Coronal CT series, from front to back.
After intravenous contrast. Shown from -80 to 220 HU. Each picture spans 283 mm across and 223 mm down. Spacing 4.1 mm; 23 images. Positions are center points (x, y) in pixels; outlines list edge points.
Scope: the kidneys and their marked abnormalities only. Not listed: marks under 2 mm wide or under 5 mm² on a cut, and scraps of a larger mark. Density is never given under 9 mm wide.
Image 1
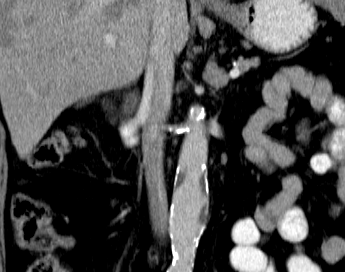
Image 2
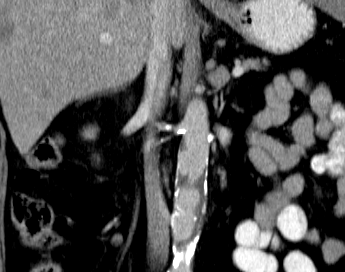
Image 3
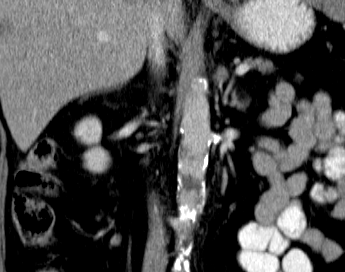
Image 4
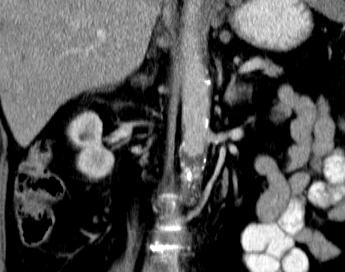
The right kidney comes into view on image 2. On image 2, right kidney center (89, 133). The right kidney has a focal abnormality of 7 by 5 mm, anterior interpolar region, seen on image 4, center (83, 138).
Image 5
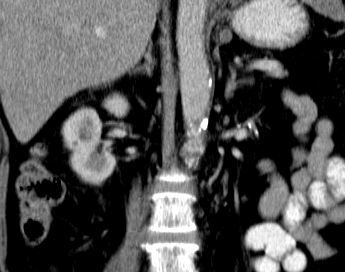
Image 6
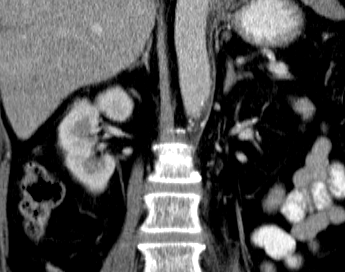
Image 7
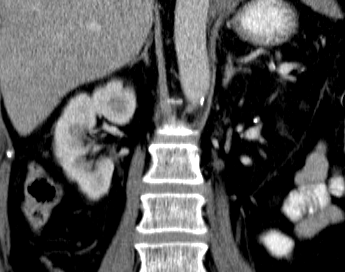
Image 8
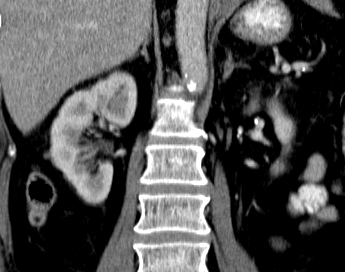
The left kidney comes into view on image 8. Image 6: right kidney center (96, 141). Focal abnormality of the right kidney, on image 5 at center (75, 142); smaller than 5 mm in this plane.
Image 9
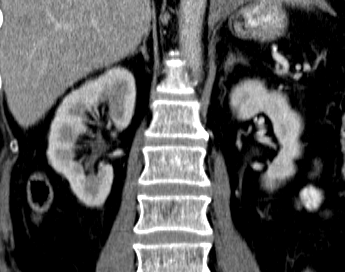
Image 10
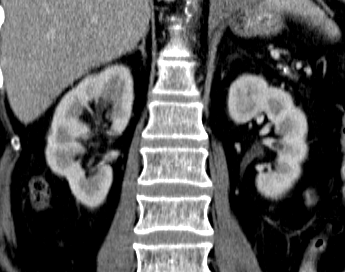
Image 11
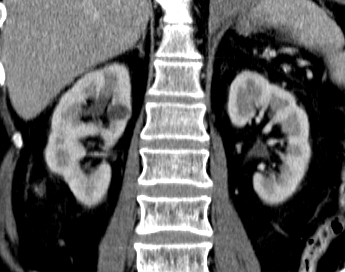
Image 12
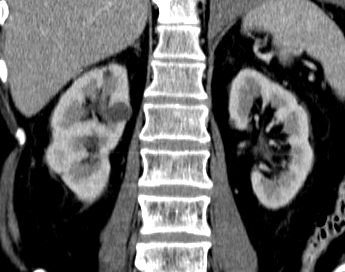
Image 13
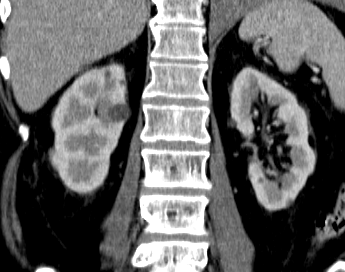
On image 10, right kidney center (89, 136) and left kidney center (267, 137). 9 by 7 mm focal abnormality of the right kidney, upper pole, seen from image 12 to 13; on image 12 it is at center (107, 74). Focal abnormality of the left kidney, medial part, at the junction of the interpolar region and upper pole, 8 by 6 mm, on images 12 to 13, widest on image 13 at center (232, 123). Another focal abnormality on the right continues beyond image 13. Another focal abnormality on the left continues beyond image 13.
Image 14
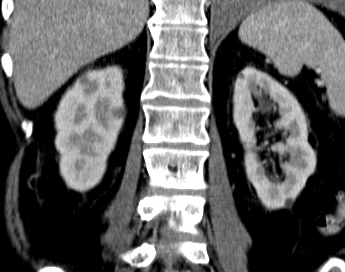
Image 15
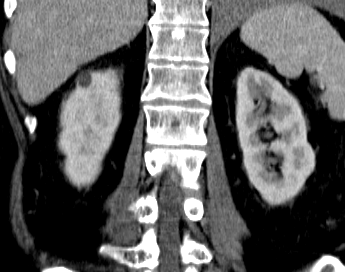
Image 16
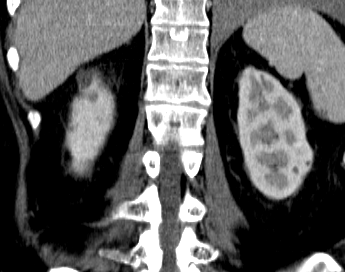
On image 15, right kidney outline (91, 71) (113, 71) (116, 76) (118, 84) (118, 94) (121, 102) (121, 113) (120, 122) (117, 126) (111, 144) (105, 153) (100, 165) (99, 172) (92, 183) (79, 187) (73, 184) (66, 174) (66, 157) (60, 148) (60, 135) (62, 130) (62, 107) (71, 93) (76, 89) (75, 82) (83, 88) (87, 88) (91, 85) (92, 80) (89, 73) and left kidney center (275, 136). Focal abnormality of the left kidney, lateral lower pole, 9 by 9 mm, on images 13 to 14, widest on image 14 at center (289, 203). The right kidney has a focal abnormality of 22 by 18 mm, medial part, at the junction of the interpolar region and upper pole, seen from image 10 to 14; on image 12 it is at outline (115, 102) (125, 102) (132, 109) (132, 115) (127, 121) (124, 121) (117, 124) (112, 124) (109, 122) (110, 120) (105, 114) (107, 109); mean about 15 HU, close to water in density. The left kidney has a focal abnormality of 6 by 4 mm, medial upper pole, seen on image 14, center (240, 75). Focal abnormality of the left kidney, posterolateral lower pole, 7 by 5 mm, on image 16 at center (295, 170). 5 by 4 mm focal abnormality of the left kidney, lateral lower pole, seen on image 16, center (308, 163). A further focal abnormality on the right goes on past image 16.
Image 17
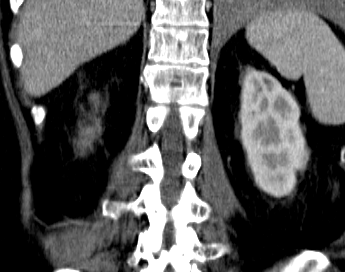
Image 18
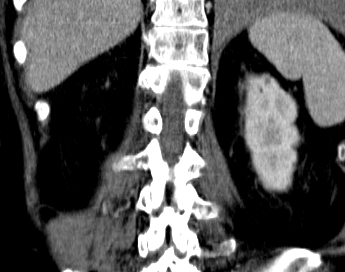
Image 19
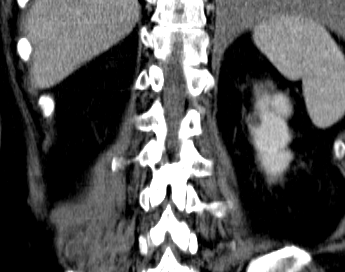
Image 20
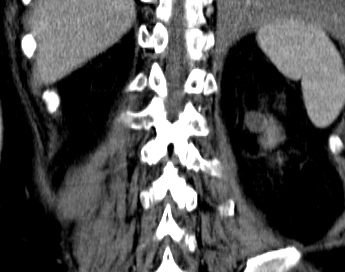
On image 18, left kidney center (272, 133). The right kidney has a focal abnormality of 12 by 9 mm, posterior upper pole, on images 16 to 17, widest on image 16 at center (92, 96); average density 60 HU, darker than the nearby kidney tissue (about 120 HU). The right kidney has a focal abnormality of 18 by 14 mm, posterolateral upper pole, on images 14 to 17, widest on image 16 at center (83, 79); attenuation near 10 HU, close to water in density. Left renal focal abnormality, on image 18 at center (261, 91); under 5 mm on this cut. The left kidney has a focal abnormality of 5 by 5 mm, posterolateral upper pole, seen on image 18, center (267, 80). Another focal abnormality on the left continues beyond image 20. Right kidney: last seen on image 17. The left kidney ends on image 20.
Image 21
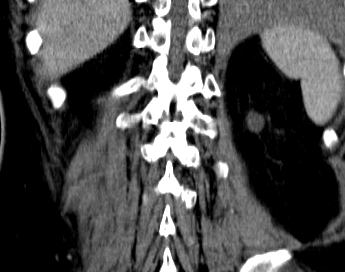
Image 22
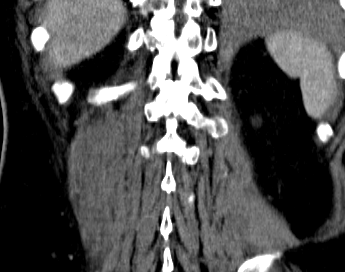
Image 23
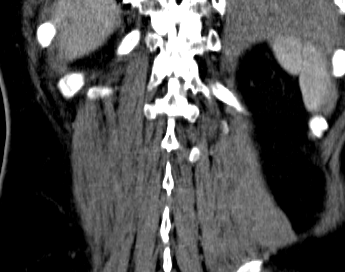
19 by 16 mm focal abnormality of the left kidney, posteromedial part, at the junction of the interpolar region and upper pole, on images 19 to 22, widest on image 20 at outline (249, 112) (260, 112) (265, 114) (267, 122) (265, 127) (262, 130) (260, 130) (258, 132) (250, 132) (244, 125) (243, 122) (244, 116) (245, 114); attenuation near 15 HU, near water density.
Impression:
The right kidney measures about 12.5 cm from pole to pole (tissue volume about 180 mL), with six marked focal abnormalities.
The left kidney measures about 12 cm from pole to pole (tissue volume about 170 mL), with eight marked focal abnormalities.